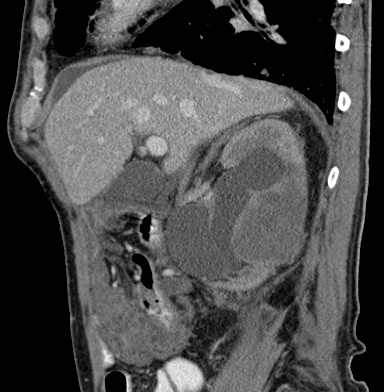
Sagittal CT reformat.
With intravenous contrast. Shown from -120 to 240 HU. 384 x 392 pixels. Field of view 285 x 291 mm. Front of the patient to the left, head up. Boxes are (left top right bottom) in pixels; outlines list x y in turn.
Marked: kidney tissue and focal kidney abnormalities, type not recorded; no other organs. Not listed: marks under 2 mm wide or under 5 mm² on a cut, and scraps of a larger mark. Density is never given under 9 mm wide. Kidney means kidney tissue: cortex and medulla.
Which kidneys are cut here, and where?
Right kidney tissue: in two parts, outline (292 257 294 259 275 267 268 279 252 291 238 293 232 292 225 287 214 285 235 277 247 265 245 259 252 262 264 262 278 261) and outline (262 120 279 120 292 130 292 134 304 148 304 162 307 166 307 183 298 181 288 181 281 183 280 180 287 176 288 174 284 170 283 164 269 150 264 148 258 149 235 167 224 167 225 148 233 135 245 126).
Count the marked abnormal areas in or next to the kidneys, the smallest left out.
One.
- Abnormality of the right kidney, 7.5 x 5.8 cm, outline (286 181 299 181 309 184 307 196 303 204 305 207 305 221 303 226 304 240 301 252 294 257 284 260 265 262 250 262 247 259 235 255 232 251 228 239 236 222 237 216 244 206 248 194 250 192 268 189 273 185); mean about 30 HU, similar to the adjacent parenchyma (40 HU).